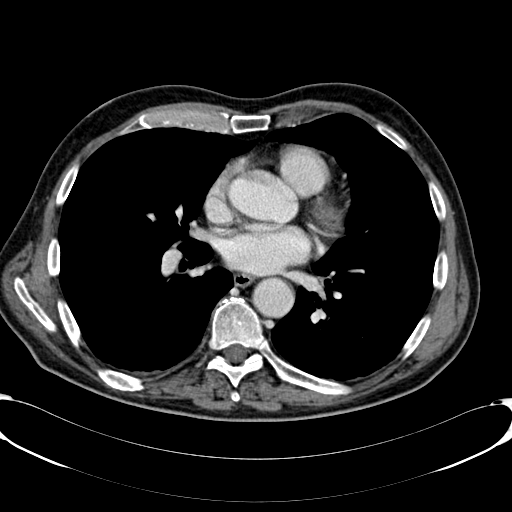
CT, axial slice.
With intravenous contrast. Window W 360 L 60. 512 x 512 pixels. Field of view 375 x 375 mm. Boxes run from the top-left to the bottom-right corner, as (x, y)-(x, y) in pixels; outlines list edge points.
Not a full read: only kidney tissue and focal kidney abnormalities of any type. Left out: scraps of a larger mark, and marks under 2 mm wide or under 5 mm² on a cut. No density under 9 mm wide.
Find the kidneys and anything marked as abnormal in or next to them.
This slice is roughly 12 cm above the level of the kidneys and shows no kidney.